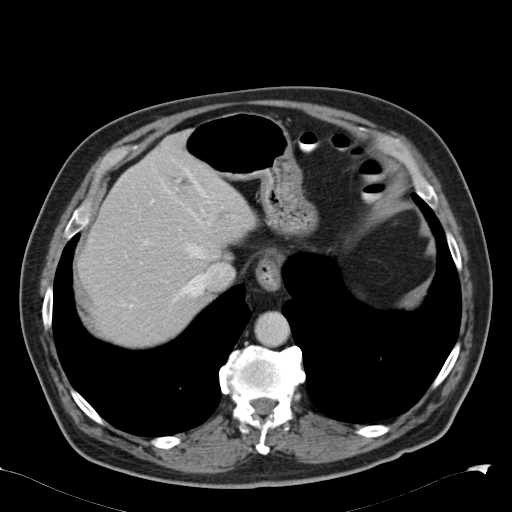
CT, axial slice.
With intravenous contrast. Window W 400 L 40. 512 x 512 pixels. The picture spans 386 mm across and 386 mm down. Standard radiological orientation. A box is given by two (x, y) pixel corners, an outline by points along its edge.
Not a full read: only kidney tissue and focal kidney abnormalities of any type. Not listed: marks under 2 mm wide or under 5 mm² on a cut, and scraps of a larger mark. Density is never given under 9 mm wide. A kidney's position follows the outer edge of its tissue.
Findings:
This slice is roughly 6 cm above the level of the kidney and shows no kidney.